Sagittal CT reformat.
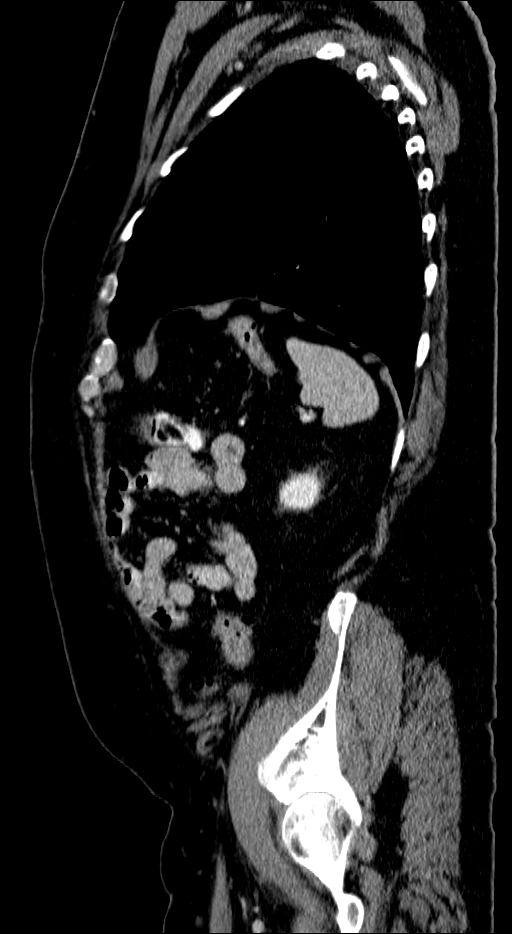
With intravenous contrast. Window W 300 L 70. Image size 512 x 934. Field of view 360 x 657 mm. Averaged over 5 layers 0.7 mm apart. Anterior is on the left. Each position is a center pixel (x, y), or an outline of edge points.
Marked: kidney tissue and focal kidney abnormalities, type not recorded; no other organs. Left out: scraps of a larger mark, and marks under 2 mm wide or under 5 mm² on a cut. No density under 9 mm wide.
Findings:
Left kidney tissue: outline (312, 471) (319, 476) (321, 480) (320, 495) (315, 504) (306, 510) (291, 510) (283, 506) (279, 497) (282, 485) (292, 476) (305, 474).